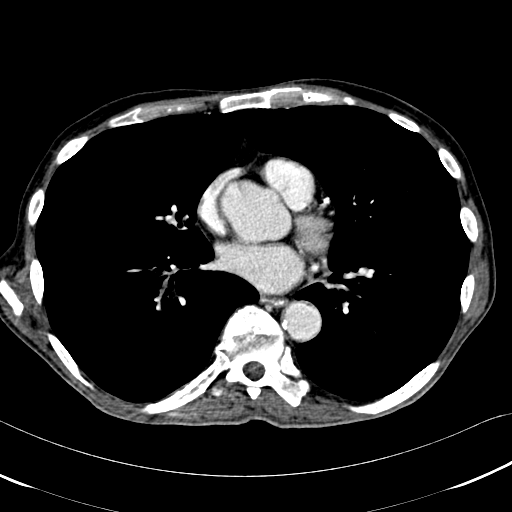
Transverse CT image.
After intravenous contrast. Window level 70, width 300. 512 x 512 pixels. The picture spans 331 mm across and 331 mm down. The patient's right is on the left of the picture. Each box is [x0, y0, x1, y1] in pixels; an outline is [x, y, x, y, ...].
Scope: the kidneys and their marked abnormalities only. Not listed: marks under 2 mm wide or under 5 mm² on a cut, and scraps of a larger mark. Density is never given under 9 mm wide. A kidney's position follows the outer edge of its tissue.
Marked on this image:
No kidney is on this slice, which lies about 8 cm above the level of the kidneys.